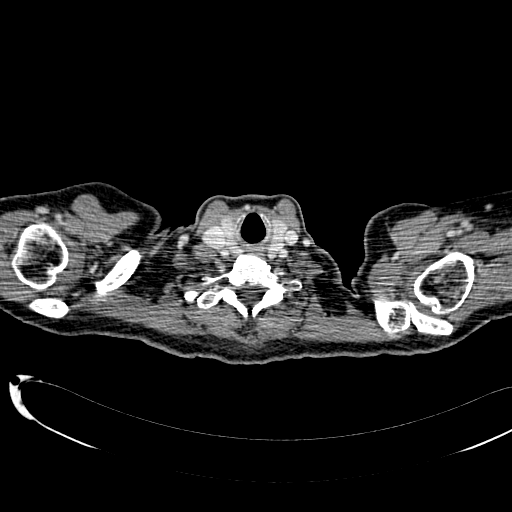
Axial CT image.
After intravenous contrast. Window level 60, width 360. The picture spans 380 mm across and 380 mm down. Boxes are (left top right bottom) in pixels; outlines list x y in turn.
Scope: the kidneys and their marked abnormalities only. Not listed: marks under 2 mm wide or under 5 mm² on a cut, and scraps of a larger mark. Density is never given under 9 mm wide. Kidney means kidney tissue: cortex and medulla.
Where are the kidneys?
The slice lies above the level of the kidneys, by roughly 26 cm; no kidney tissue is cut.
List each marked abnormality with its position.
None.